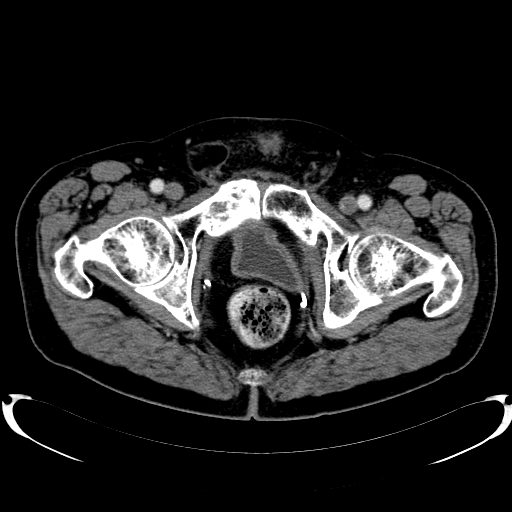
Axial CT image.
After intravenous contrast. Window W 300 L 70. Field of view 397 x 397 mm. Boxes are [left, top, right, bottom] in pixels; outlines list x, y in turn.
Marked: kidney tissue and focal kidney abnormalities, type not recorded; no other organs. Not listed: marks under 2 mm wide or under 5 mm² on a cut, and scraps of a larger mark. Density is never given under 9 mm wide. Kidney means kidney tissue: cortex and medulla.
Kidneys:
No kidney is on this slice, which lies roughly 18 cm below the level of the kidneys.